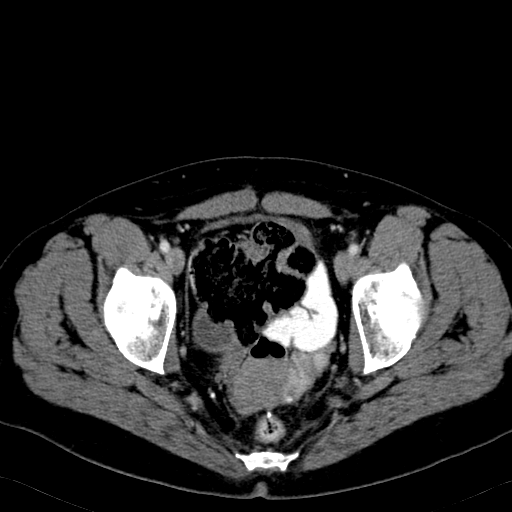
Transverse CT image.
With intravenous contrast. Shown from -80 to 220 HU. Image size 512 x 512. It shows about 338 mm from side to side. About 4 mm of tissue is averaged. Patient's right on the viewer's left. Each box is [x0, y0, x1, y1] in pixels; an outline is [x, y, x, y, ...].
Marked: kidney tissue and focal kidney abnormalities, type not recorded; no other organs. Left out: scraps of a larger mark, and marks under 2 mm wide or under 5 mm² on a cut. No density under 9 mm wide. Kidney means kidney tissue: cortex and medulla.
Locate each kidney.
No kidney is on this slice, which lies roughly 14 cm below the level of the kidneys.
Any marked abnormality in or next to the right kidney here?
No.
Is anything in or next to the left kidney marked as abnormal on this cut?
No.